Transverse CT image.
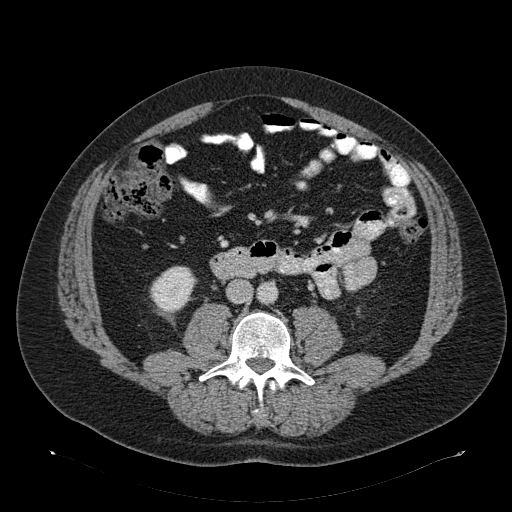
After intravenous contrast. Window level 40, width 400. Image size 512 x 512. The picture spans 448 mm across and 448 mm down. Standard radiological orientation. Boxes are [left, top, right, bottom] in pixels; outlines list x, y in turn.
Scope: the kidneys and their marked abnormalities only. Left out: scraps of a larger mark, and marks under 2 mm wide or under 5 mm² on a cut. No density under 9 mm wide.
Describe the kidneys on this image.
The right renal parenchyma is at [149, 264, 196, 314], cut through its lower pole. The left kidney is not seen on this cut.
No lesion is recorded in the right kidney on this cut.